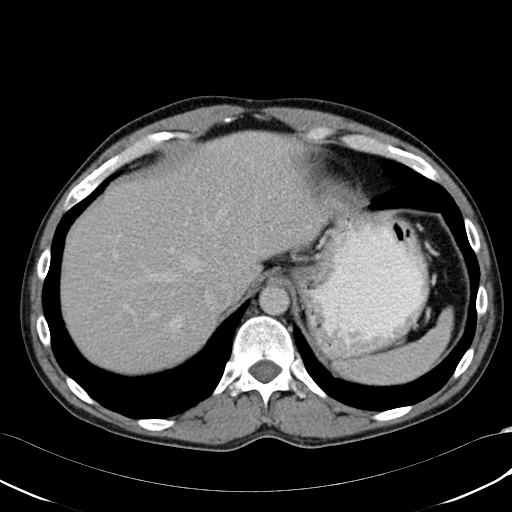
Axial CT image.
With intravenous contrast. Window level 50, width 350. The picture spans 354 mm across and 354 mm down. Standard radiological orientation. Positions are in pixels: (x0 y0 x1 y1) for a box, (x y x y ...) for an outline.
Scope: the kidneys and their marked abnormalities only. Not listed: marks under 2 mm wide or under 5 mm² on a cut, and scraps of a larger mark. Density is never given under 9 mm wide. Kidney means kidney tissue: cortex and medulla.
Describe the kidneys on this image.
The slice lies above the level of the kidneys, by about 3 cm; no kidney tissue is cut.